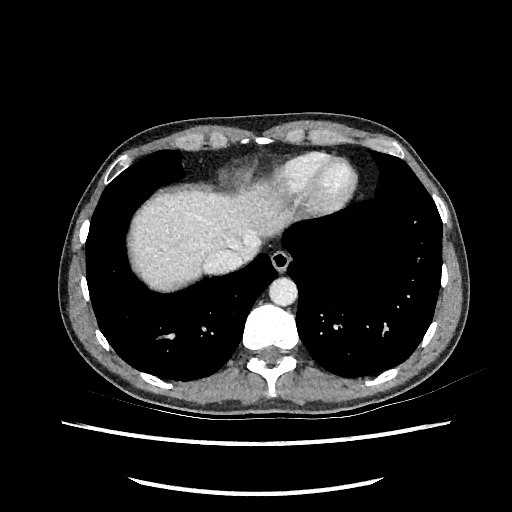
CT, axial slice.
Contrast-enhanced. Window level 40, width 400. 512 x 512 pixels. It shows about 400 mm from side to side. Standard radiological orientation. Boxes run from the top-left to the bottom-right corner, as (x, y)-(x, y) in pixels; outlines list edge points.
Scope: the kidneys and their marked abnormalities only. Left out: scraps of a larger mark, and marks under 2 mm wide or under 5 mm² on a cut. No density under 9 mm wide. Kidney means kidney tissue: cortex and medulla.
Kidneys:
This slice is about 6 cm above the level of the kidneys and shows no kidney.